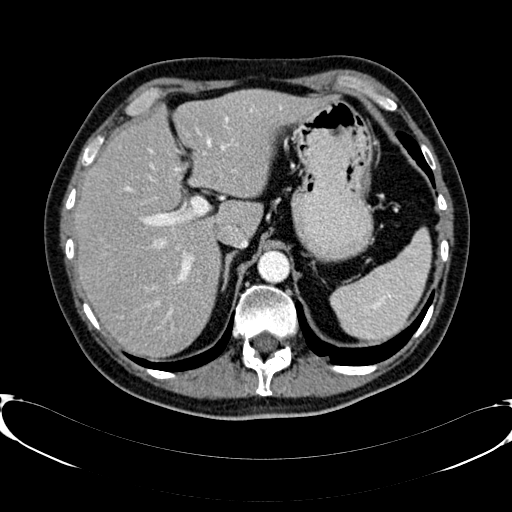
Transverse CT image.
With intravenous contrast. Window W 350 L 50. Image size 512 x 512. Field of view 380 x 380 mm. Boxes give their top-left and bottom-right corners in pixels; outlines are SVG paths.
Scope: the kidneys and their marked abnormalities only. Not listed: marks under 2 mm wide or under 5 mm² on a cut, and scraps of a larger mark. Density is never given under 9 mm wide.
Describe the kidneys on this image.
The slice lies above the level of the kidneys, by about 3 cm; no kidney tissue is cut.